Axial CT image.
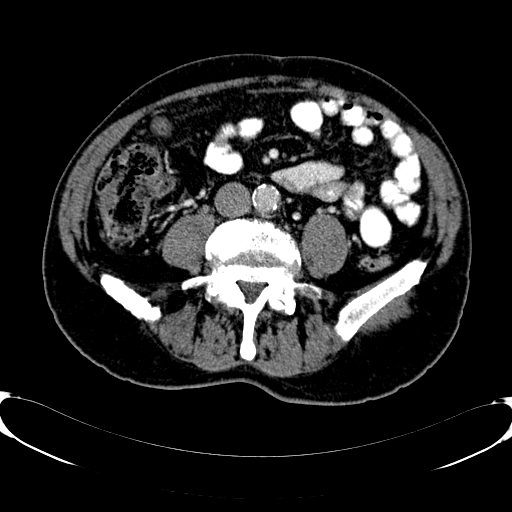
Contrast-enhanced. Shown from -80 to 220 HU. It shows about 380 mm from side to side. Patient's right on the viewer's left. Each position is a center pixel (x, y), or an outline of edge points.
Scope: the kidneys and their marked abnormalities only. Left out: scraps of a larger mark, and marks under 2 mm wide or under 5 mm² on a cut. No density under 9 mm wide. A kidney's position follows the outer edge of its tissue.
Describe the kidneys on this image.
This slice is less than 3 cm below the level of the kidneys and shows no kidney.